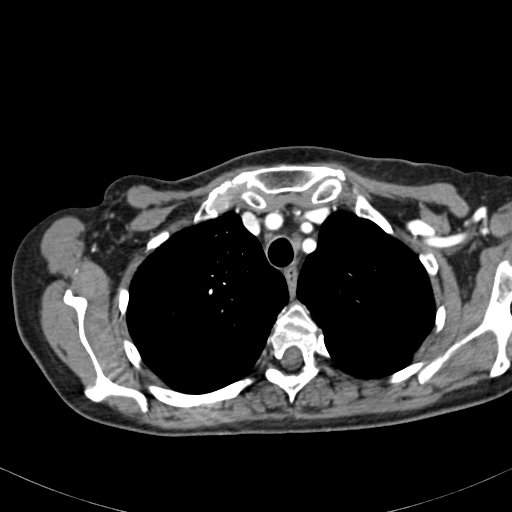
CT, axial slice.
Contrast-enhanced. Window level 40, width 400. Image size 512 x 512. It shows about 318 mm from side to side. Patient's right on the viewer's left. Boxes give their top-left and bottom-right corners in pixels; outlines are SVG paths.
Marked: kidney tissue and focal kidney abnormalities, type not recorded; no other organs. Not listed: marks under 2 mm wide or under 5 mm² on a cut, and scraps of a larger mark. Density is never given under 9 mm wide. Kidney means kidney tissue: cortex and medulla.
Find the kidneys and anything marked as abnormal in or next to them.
The slice lies above the level of the kidneys, by roughly 21 cm; no kidney tissue is cut.